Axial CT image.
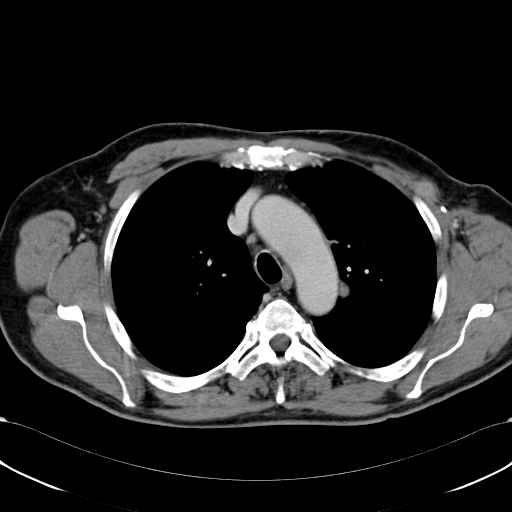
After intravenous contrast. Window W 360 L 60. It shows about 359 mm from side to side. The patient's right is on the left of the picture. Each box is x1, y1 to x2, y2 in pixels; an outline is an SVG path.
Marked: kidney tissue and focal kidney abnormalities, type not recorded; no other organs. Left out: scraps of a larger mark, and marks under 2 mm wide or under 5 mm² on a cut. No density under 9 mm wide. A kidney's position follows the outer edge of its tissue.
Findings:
This slice is about 21 cm above the level of the kidneys and shows no kidney.